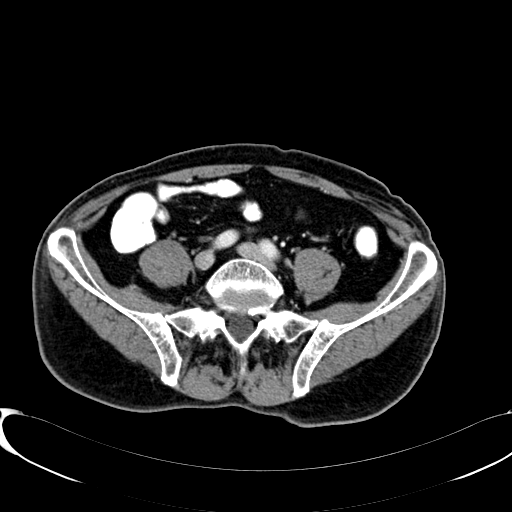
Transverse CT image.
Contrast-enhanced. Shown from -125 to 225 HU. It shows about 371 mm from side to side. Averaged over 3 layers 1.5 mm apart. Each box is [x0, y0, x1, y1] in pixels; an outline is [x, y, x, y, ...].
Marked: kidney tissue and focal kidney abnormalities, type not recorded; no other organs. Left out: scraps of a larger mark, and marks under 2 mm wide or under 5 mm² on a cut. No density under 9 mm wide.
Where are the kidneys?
This slice is roughly 8 cm below the level of the kidneys and shows no kidney.
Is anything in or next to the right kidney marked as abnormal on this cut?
No.
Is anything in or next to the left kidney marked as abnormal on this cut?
No.